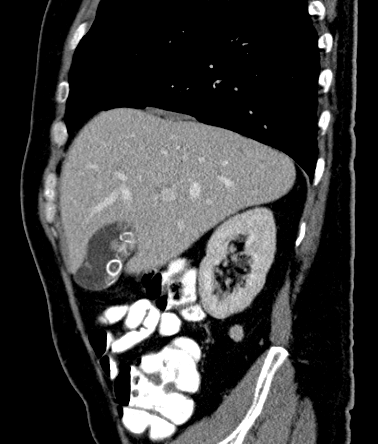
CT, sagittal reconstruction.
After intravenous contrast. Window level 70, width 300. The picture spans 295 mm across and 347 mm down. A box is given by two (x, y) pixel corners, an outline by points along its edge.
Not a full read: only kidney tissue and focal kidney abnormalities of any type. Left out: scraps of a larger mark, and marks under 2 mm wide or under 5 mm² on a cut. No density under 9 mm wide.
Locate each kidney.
Right kidney tissue: (196, 206)-(278, 322).
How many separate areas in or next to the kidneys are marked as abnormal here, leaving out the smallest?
None.
No focal abnormality is marked in the right kidney on this image.